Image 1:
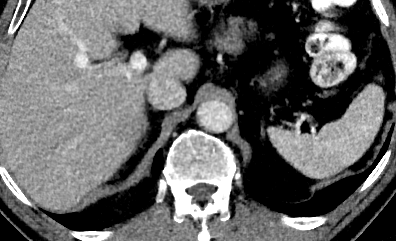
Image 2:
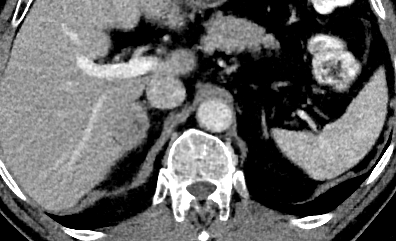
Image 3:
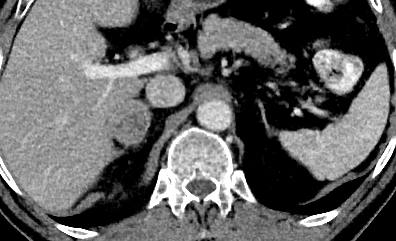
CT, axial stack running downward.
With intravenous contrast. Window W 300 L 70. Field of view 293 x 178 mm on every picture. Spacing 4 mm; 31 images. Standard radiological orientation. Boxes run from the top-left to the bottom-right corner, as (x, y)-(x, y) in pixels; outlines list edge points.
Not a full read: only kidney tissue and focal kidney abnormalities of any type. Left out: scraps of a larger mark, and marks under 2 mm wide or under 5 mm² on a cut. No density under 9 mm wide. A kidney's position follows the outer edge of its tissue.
A mass on the right continues beyond image 3.
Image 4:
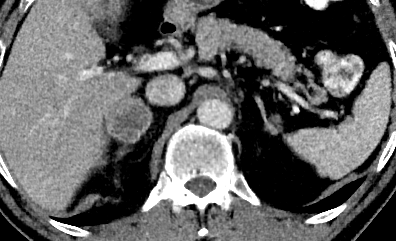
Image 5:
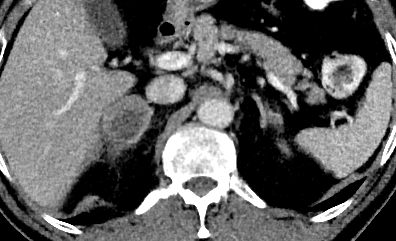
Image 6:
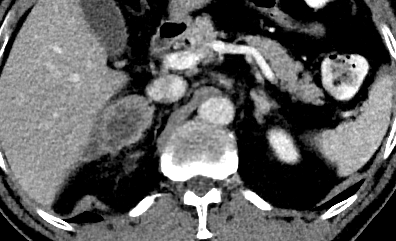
Left kidney: first seen on image 6. A mass on the right continues beyond image 6.
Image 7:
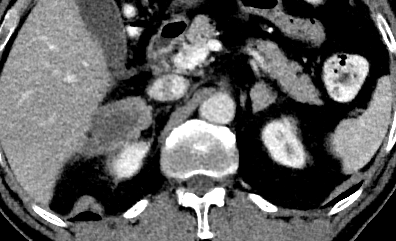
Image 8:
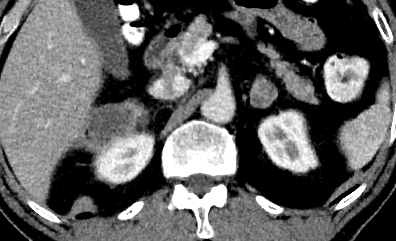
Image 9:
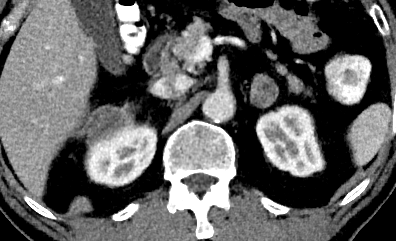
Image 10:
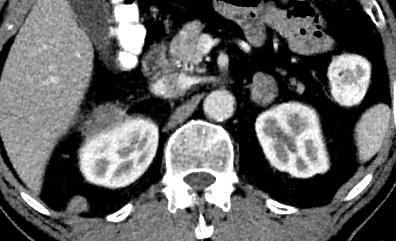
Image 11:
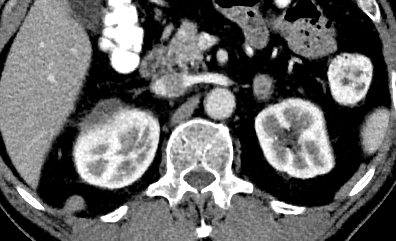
The right kidney comes into view on image 7. On image 10, right kidney outline (132, 117) (142, 118) (150, 121) (155, 125) (158, 130) (157, 147) (153, 159) (148, 167) (136, 180) (124, 186) (110, 188) (107, 186) (97, 185) (89, 182) (85, 178) (80, 167) (80, 153) (82, 145) (93, 135) (111, 127) (117, 126) and left kidney (253, 100)-(331, 180). On the right, a mass goes on past image 11.
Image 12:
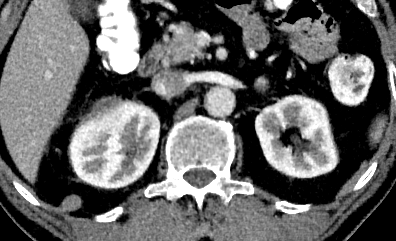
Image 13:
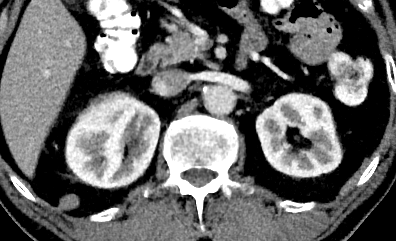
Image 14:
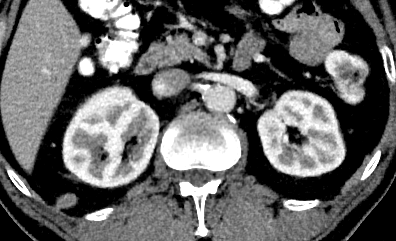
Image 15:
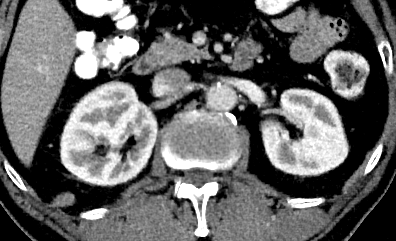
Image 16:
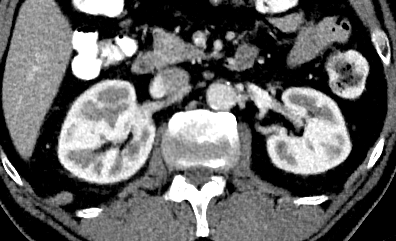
Image 15: right kidney (59, 80)-(159, 187) and left kidney (259, 86)-(351, 178). Mass next to the right kidney, 62 x 34 mm, on images 2 to 13, widest on image 7 at outline (130, 98) (141, 99) (149, 106) (151, 110) (150, 126) (143, 129) (137, 138) (122, 144) (106, 154) (83, 157) (80, 154) (79, 141) (94, 113) (101, 107); probably arising from the adrenal gland; about 50 HU inside, hypodense to the adjacent parenchyma (125 HU).
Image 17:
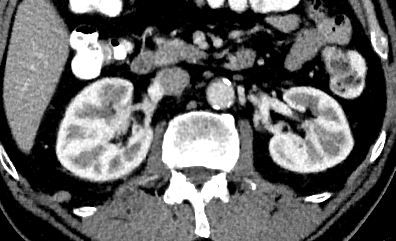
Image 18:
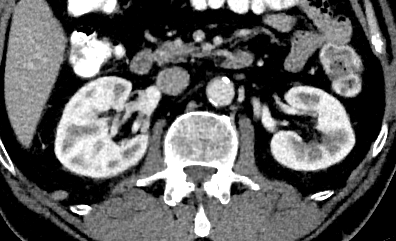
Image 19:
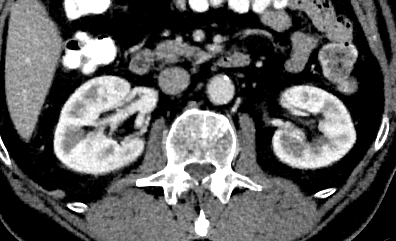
Image 17: right kidney (54, 75)-(154, 183) and left kidney (267, 85)-(355, 175). Images 17 to 19: no focal abnormality recorded.
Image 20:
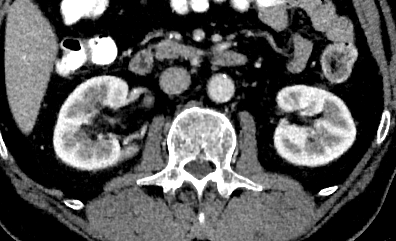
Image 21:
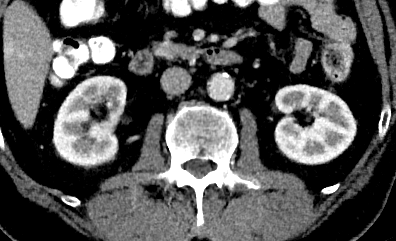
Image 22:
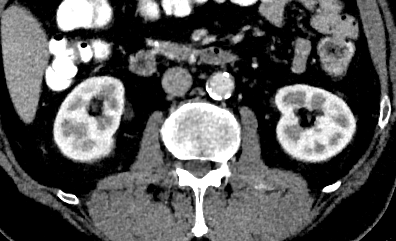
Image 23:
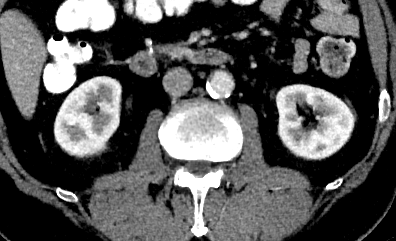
Image 23: right kidney (52, 74)-(124, 159) and left kidney (274, 82)-(356, 162). Images 20 to 23: no focal abnormality recorded.
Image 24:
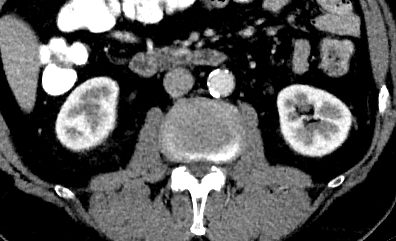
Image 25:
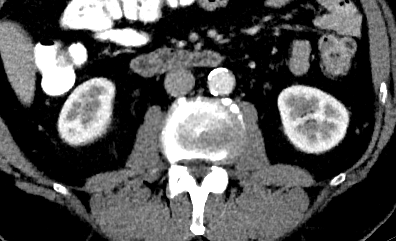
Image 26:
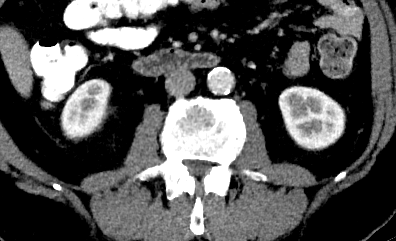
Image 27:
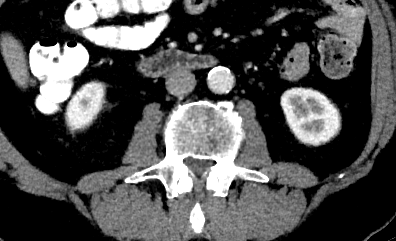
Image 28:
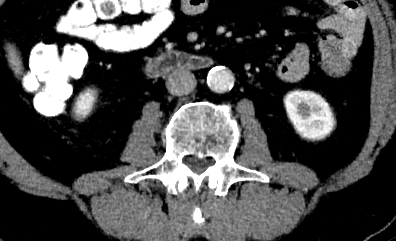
Image 28: right kidney (70, 84)-(101, 123) and left kidney (282, 88)-(337, 143). Focal abnormality of the left kidney, lower third, 7 x 5 mm, seen on image 28, (298, 102)-(309, 111). The right kidney ends on image 28.
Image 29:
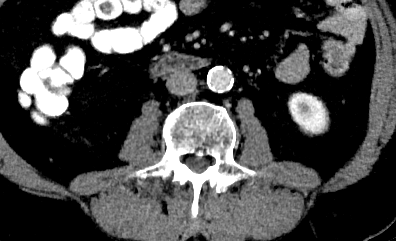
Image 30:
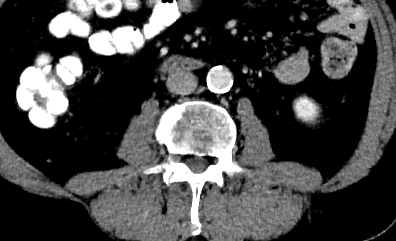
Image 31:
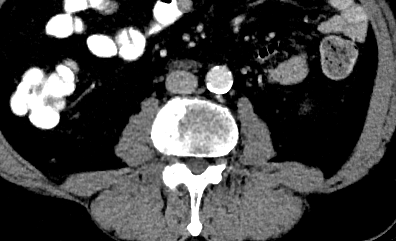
Left kidney: last seen on image 30.
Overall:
The right kidney has about 200 mL of tissue and no marked focal abnormalities, not counting the mass next to it (probably arising from the adrenal gland).
The left kidney measures about 11 cm from pole to pole (tissue volume about 200 mL), with one marked focal abnormality seen on these images.